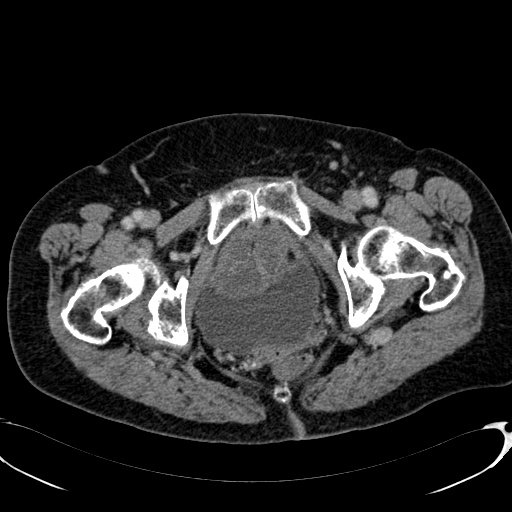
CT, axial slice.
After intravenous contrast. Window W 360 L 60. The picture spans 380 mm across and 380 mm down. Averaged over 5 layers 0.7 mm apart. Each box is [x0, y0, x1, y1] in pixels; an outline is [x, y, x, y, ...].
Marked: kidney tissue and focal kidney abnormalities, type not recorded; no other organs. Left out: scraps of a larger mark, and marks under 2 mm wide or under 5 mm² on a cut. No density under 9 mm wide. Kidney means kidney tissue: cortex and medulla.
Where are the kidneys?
This slice is about 14 cm below the level of the kidneys and shows no kidney.
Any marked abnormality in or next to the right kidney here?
No.
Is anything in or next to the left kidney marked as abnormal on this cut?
No.